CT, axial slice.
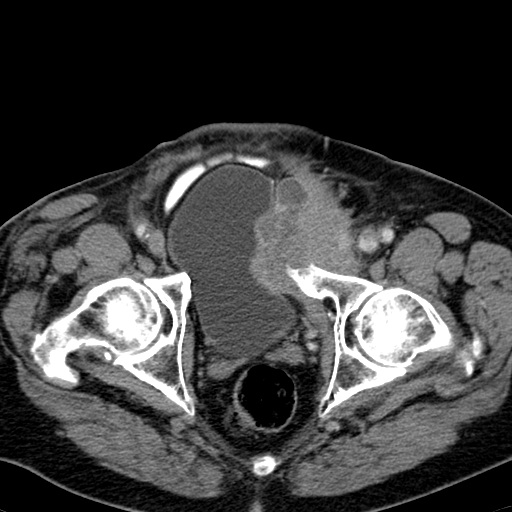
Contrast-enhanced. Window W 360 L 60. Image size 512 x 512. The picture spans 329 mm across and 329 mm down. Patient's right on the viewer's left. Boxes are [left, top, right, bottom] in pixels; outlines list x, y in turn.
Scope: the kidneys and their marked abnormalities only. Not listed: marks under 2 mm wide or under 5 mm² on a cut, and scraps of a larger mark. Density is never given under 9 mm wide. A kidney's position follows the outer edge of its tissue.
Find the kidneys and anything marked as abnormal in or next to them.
The slice lies below the level of the kidneys, by about 16 cm; no kidney tissue is cut.